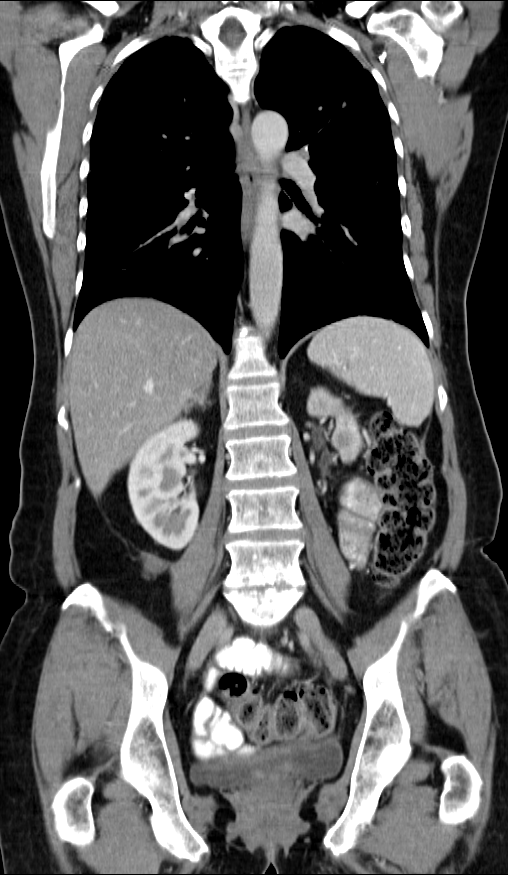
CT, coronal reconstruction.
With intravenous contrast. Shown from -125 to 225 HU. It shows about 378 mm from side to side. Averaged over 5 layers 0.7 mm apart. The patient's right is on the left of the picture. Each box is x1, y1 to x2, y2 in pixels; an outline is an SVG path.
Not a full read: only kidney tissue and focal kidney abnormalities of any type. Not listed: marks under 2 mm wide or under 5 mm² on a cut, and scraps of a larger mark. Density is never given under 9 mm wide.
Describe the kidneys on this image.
Right kidney tissue: outline M184 420L193 421L197 427V433L191 441L185 444L186 449L182 461L184 469L183 482L185 490L180 495V496L182 497L185 491H189L191 489L194 490L199 507V517L195 533L190 542L181 550H172L157 542L138 522L129 498L128 478L131 463L138 449L143 443L154 433H157L165 427L172 425L178 421Z. Left kidney tissue: outline M316 388L325 389L333 396L340 399L345 407L349 409L356 417L358 428L363 439V445L355 460L349 464H345L341 461L340 453L332 444V434L336 426L335 419L331 415L317 418L310 416L308 413L307 403L309 396L312 390Z.
No focal abnormality is marked in either kidney on this image.